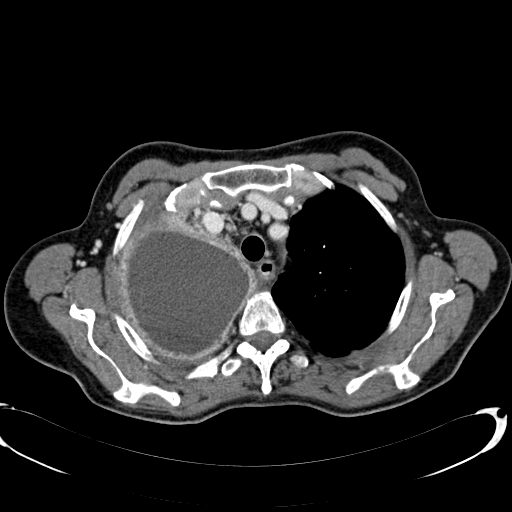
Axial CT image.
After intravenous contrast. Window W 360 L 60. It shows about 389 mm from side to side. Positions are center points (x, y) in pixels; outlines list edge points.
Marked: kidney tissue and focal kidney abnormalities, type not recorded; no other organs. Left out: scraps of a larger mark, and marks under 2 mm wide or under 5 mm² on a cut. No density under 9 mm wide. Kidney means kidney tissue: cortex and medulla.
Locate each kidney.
The slice lies above the level of the kidney, by about 23 cm; no kidney tissue is cut.
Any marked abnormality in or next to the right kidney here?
No.
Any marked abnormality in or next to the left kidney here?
No.